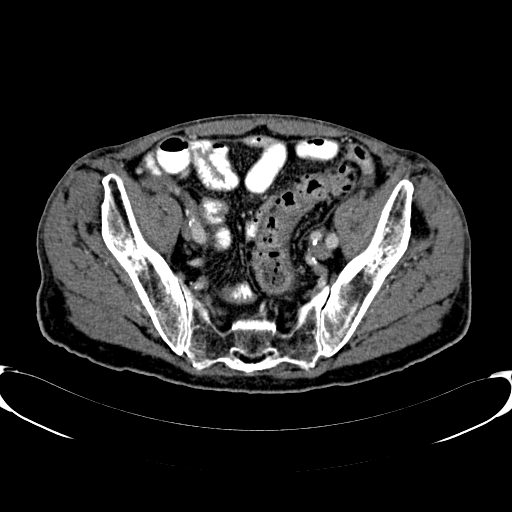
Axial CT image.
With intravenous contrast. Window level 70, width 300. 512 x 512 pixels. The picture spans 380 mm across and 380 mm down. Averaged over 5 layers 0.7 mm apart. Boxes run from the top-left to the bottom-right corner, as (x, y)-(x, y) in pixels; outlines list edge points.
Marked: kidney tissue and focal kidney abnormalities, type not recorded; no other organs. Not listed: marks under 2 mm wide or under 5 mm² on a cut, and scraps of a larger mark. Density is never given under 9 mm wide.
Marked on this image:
This slice is roughly 13 cm below the level of the kidneys and shows no kidney.